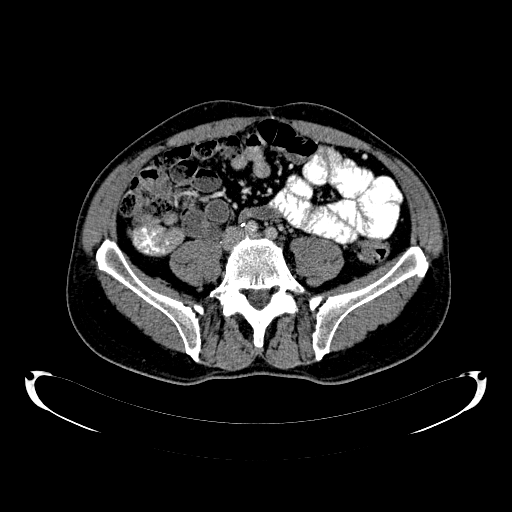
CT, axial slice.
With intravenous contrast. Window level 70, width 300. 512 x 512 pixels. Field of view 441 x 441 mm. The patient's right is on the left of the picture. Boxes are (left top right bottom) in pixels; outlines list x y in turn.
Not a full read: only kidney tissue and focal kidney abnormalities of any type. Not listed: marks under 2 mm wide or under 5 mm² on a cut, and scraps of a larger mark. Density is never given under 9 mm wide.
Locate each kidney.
This slice is roughly 3 cm below the level of the kidneys and shows no kidney.
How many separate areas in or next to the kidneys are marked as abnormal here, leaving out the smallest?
None.